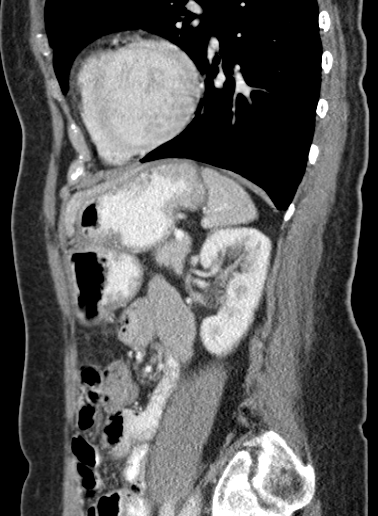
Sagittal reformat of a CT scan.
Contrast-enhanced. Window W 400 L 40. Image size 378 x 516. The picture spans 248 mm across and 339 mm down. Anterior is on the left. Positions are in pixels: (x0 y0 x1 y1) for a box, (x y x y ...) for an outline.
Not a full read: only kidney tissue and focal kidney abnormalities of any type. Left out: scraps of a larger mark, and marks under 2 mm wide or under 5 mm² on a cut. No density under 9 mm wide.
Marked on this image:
Left kidney tissue: outline (235 227 248 227 257 229 268 238 270 242 269 267 263 282 263 289 259 302 255 308 255 317 247 328 245 335 236 345 226 353 217 355 212 353 205 347 200 331 202 323 206 318 215 316 228 303 229 283 227 278 225 276 219 276 219 273 217 271 206 269 199 257 204 243 215 231 223 228).
The left kidney shows no marked abnormality here.